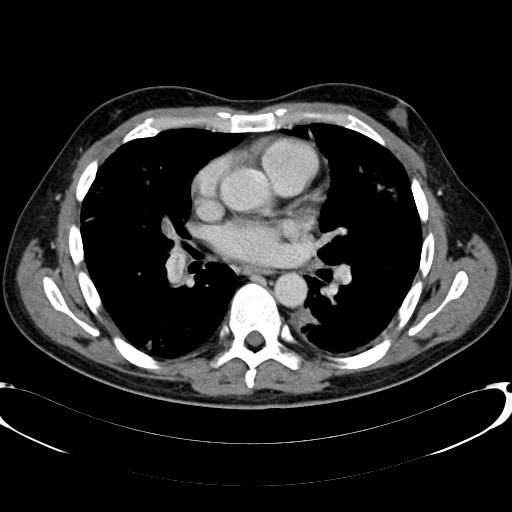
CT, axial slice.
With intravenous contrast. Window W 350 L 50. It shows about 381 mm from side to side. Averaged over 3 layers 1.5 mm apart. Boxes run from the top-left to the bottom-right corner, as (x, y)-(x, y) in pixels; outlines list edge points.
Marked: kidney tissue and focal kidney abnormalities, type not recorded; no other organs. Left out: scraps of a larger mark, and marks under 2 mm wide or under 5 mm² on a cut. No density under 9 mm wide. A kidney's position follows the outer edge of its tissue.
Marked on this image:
This slice is roughly 12 cm above the level of the kidneys and shows no kidney.